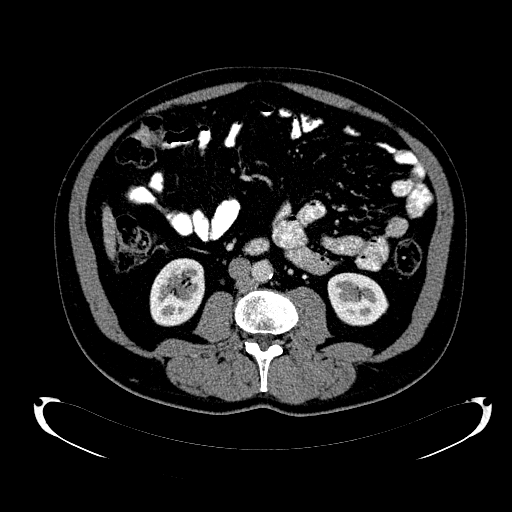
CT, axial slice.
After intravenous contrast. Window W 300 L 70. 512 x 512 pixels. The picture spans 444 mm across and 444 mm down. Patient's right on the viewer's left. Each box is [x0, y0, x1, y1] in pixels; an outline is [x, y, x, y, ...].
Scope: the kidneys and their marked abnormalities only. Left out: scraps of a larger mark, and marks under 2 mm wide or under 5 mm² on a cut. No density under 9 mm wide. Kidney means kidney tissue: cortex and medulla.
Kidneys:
Right kidney tissue: [148, 256, 207, 328]; the slice crosses its lower pole. The left renal parenchyma is at [326, 271, 389, 328], at the level of its lower pole.
No focal abnormality is marked in either kidney on this image.